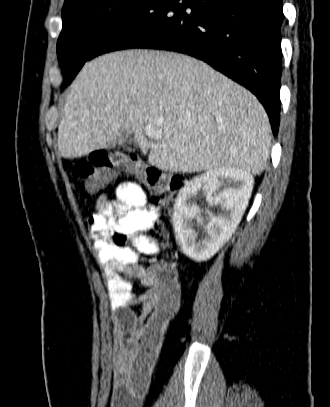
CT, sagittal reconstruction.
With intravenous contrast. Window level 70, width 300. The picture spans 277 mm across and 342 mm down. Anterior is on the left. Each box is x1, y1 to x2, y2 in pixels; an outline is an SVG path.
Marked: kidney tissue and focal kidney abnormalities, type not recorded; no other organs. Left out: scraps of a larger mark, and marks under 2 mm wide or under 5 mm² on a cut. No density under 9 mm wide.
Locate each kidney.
Right kidney tissue: outline M221 168H234L236 170L247 172L254 179L252 195L250 202L245 209L242 218L239 221V225L233 237L211 259L202 263H197L192 261L182 253L176 241L173 227L174 207L181 189L186 185L189 180L193 179L197 175H200L202 173L219 170Z.
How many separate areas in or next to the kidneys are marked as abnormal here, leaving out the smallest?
None.
No focal abnormality is marked in the right kidney on this image.